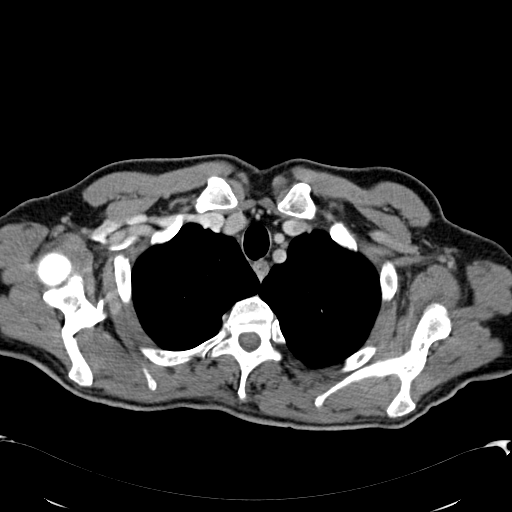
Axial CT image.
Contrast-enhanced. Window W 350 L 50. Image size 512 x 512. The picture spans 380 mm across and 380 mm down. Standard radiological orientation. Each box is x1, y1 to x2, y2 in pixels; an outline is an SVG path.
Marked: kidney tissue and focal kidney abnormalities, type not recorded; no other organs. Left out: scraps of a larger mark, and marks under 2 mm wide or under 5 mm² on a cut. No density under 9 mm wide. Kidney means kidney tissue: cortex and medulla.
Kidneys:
This slice is roughly 23 cm above the level of the kidneys and shows no kidney.